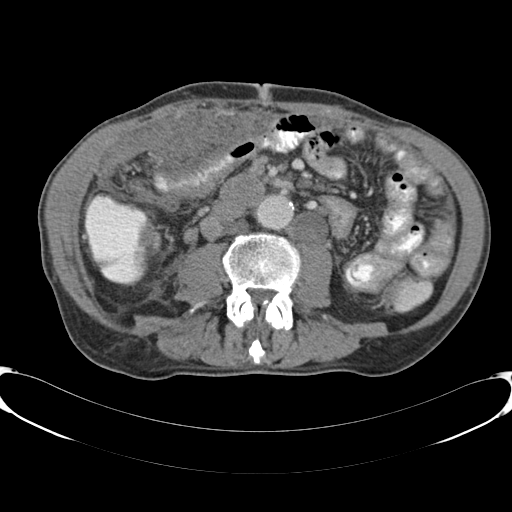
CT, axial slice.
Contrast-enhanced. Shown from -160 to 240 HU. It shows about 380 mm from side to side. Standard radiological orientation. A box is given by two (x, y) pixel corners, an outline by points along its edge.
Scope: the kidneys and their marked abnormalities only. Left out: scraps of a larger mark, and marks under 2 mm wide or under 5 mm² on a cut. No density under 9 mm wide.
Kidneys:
No kidney is on this slice, which lies less than 3 cm below the level of the kidneys.